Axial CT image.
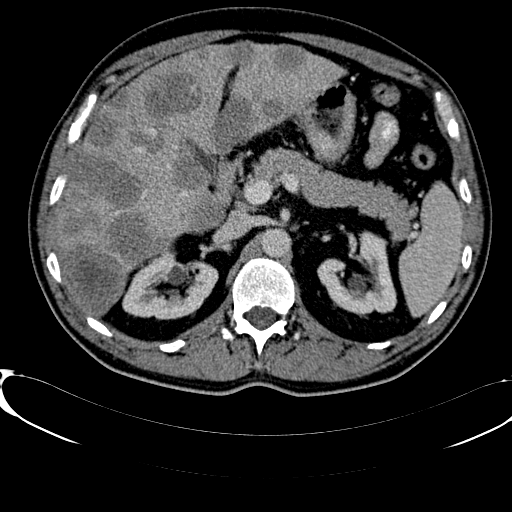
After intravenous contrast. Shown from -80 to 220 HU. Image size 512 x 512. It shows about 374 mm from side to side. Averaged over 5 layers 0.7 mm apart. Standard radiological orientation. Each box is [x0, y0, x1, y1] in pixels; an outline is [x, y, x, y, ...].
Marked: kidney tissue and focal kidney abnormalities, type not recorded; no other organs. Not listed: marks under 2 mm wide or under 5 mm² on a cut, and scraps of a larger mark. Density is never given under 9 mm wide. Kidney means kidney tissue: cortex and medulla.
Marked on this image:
Right kidney tissue: outline [167, 251, 175, 253, 175, 260, 177, 261, 175, 263, 177, 265, 174, 266, 167, 275, 167, 283, 163, 283, 162, 285, 157, 287, 157, 291, 161, 295, 163, 295, 165, 298, 167, 298, 168, 295, 178, 295, 183, 300, 184, 300, 185, 296, 187, 296, 189, 293, 190, 285, 192, 288, 193, 288, 194, 278, 196, 277, 196, 275, 192, 271, 188, 271, 186, 268, 185, 270, 182, 270, 178, 264, 195, 263, 208, 264, 218, 272, 218, 281, 212, 288, 211, 293, 204, 299, 203, 304, 196, 311, 180, 318, 157, 319, 156, 316, 139, 317, 141, 316, 130, 314, 123, 308, 123, 300, 125, 299, 127, 290, 129, 289, 131, 282, 133, 281, 137, 272, 139, 272, 142, 268, 148, 266, 153, 260]. Left kidney tissue: outline [363, 233, 370, 233, 373, 237, 379, 238, 380, 241, 385, 242, 387, 260, 389, 261, 390, 274, 392, 275, 393, 285, 394, 289, 396, 290, 397, 299, 396, 307, 393, 311, 375, 311, 366, 315, 350, 312, 347, 309, 344, 309, 334, 303, 333, 299, 327, 292, 326, 287, 320, 281, 319, 275, 317, 273, 320, 264, 327, 259, 337, 259, 344, 263, 344, 268, 337, 273, 337, 276, 347, 289, 357, 290, 358, 292, 365, 293, 369, 292, 374, 288, 374, 276, 372, 275, 370, 268, 367, 266, 366, 262, 361, 259, 360, 256, 360, 238, 361, 234].
17 by 14 mm focal lesion of the right kidney, anteromedial part, outline [175, 265, 181, 267, 183, 270, 184, 270, 185, 268, 188, 269, 190, 280, 187, 279, 182, 283, 177, 285, 167, 282, 168, 279, 167, 274, 171, 270, 172, 267]; mean about 15 HU, near water density, darker than the nearby kidney tissue (about 90 HU).
No focal lesion is recorded in the left kidney on this cut.